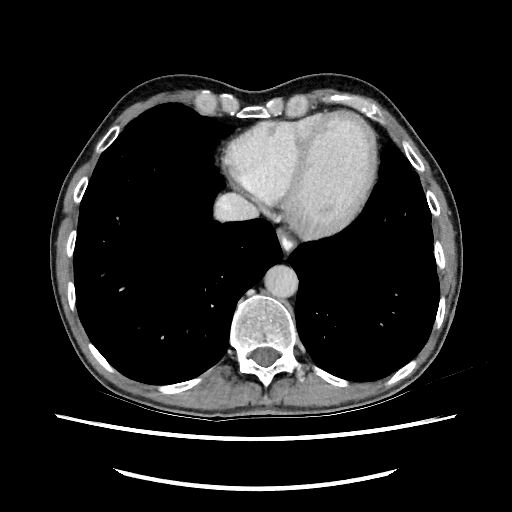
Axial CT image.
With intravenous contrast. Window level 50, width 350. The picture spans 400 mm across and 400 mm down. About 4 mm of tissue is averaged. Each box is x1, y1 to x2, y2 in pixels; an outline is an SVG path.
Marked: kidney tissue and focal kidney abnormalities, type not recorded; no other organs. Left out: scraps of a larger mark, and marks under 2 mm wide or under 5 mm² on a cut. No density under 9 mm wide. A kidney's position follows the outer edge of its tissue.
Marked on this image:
No kidney is on this slice, which lies about 3 cm above the level of the kidneys.